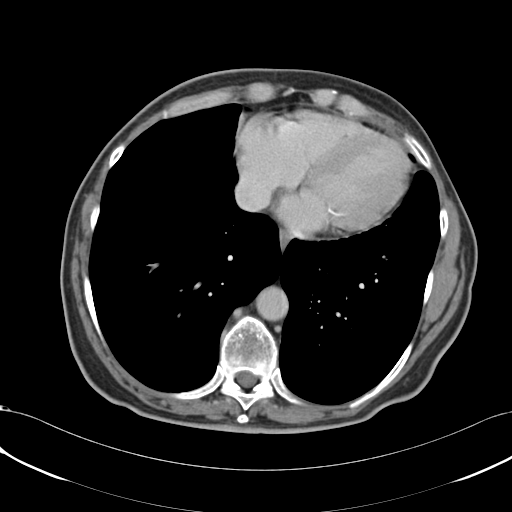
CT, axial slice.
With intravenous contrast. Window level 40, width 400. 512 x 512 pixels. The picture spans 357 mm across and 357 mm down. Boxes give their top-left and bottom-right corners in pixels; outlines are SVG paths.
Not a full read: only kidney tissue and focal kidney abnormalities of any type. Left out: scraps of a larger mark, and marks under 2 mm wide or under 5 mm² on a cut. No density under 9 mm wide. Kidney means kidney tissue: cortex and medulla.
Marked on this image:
This slice is roughly 10 cm above the level of the kidneys and shows no kidney.